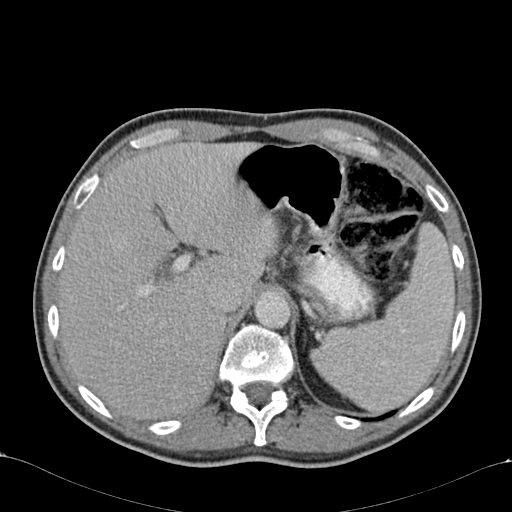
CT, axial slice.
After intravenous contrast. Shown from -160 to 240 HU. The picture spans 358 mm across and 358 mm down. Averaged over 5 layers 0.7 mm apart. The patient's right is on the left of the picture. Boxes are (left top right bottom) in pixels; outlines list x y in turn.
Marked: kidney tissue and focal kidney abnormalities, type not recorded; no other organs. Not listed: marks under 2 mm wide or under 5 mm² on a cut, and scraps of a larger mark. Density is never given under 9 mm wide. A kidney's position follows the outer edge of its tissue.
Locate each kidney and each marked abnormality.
No kidney is on this slice, which lies less than 3 cm above the level of the kidney.